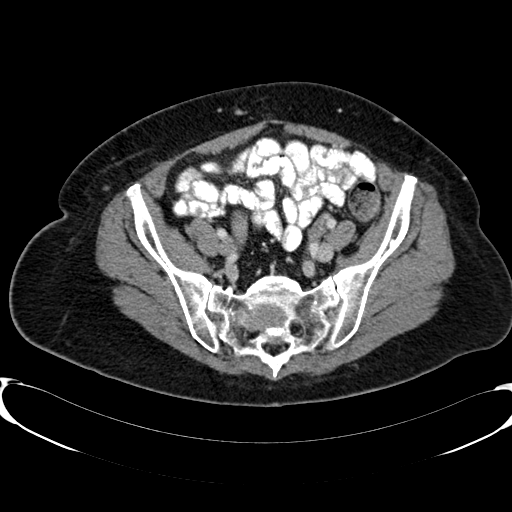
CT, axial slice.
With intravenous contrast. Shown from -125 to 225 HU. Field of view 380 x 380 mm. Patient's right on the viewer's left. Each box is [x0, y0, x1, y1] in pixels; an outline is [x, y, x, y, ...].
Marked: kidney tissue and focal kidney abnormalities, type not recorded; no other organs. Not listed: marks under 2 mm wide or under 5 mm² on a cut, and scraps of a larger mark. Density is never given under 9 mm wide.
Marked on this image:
This slice is about 9 cm below the level of the kidneys and shows no kidney.